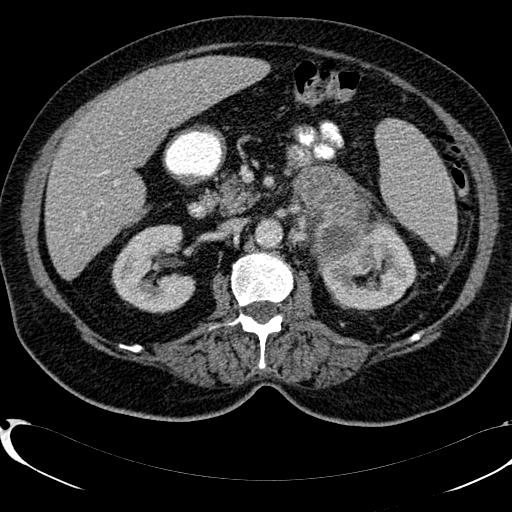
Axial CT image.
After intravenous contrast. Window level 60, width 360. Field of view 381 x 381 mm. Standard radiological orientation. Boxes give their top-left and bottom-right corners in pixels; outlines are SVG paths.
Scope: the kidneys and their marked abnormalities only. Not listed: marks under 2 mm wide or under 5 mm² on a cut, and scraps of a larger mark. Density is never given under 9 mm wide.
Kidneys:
The right renal parenchyma is at x1=111 y1=223 x2=197 y2=314; the slice crosses its middle third. Left kidney tissue: outline M384 226L391 227L409 249L415 265L414 284L404 293L398 301L394 304L385 306L384 308L360 310L341 304L333 296L331 291L323 282L322 270L324 266L352 254L357 249L360 248L359 247L361 246V243L364 239L369 237L378 228Z.
Mass next to the left kidney, 7.4 x 5.1 cm, outline M318 166L336 167L342 172L346 173L355 184L367 212L365 235L360 247L353 254L328 265H322L316 252L317 227L321 217V214L316 208L311 206L298 193L296 189V181L299 175L306 169Z; more likely adrenal than renal; mean about 60 HU, lower than the kidney tissue beside it (about 95 HU).
No focal abnormality is marked in the right kidney on this image.